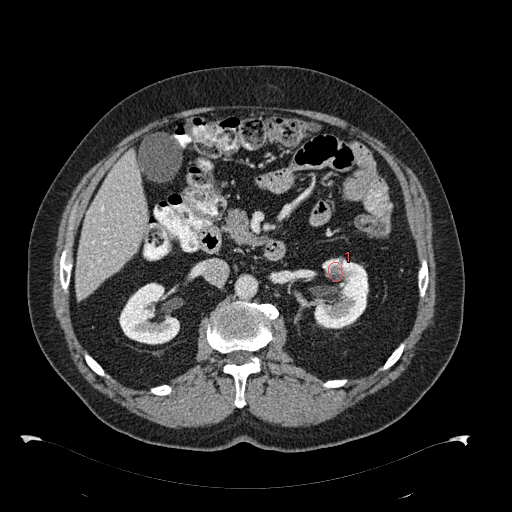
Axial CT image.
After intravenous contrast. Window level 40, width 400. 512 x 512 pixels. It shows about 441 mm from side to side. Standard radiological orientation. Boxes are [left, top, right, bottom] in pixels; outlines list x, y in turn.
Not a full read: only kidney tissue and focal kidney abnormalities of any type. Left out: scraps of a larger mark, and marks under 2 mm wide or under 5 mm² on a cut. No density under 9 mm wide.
Right kidney tissue: outline [150, 283, 157, 283, 163, 286, 165, 288, 165, 295, 163, 300, 154, 303, 147, 308, 148, 310, 153, 312, 153, 316, 149, 319, 150, 321, 152, 323, 159, 324, 164, 322, 167, 318, 174, 318, 178, 320, 179, 324, 178, 334, 173, 339, 159, 345, 147, 344, 146, 342, 129, 338, 124, 333, 120, 323, 122, 311, 130, 298, 140, 288], at the level of its interpolar region. Left kidney tissue: outline [330, 259, 339, 259, 339, 262, 341, 264, 343, 263, 344, 259, 354, 262, 355, 264, 358, 264, 365, 268, 368, 277, 369, 290, 365, 310, 355, 322, 347, 326, 341, 327, 340, 329, 331, 329, 330, 327, 320, 325, 317, 322, 315, 316, 318, 301, 322, 301, 328, 305, 332, 305, 334, 303, 339, 302, 344, 296, 344, 288, 347, 284, 343, 279, 340, 279, 340, 267, 337, 264, 332, 265, 330, 268, 330, 275, 327, 275, 323, 268, 324, 262].
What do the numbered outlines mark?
1. 14 mm focal lesion of the left kidney, anterior part, attenuation near 40 HU, darker than the nearby kidney tissue (about 135 HU).
Marked but not outlined on the picture:
Focal lesion of the left kidney, 6 mm, at [338, 256, 345, 265].